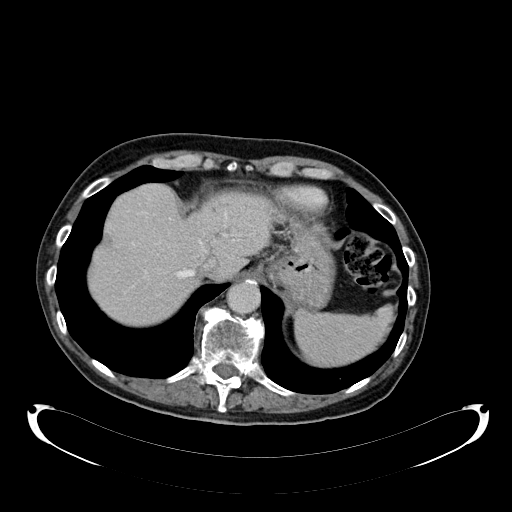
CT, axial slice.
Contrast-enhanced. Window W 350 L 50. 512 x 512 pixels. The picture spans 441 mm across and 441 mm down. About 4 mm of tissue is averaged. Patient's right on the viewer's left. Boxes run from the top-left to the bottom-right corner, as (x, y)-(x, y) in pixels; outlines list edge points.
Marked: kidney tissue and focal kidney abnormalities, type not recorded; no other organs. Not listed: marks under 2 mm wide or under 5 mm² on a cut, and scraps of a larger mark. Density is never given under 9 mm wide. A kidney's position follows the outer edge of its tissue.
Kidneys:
This slice is less than 3 cm above the level of the kidneys and shows no kidney.